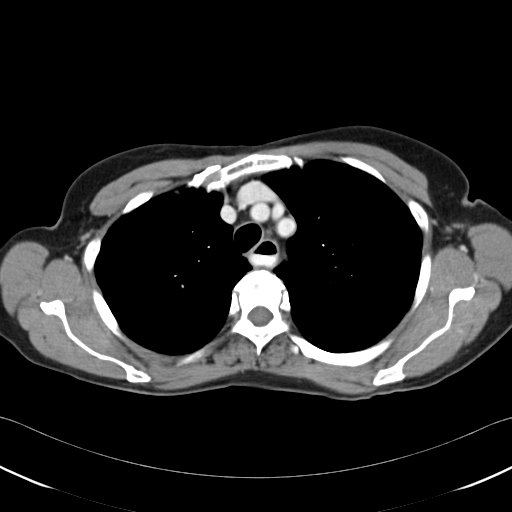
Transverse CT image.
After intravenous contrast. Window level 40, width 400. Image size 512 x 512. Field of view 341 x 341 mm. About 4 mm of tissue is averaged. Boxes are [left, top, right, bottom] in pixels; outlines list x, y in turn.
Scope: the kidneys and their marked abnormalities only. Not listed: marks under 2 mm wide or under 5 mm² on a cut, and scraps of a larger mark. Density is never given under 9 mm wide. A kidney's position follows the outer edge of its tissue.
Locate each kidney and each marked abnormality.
No kidney is on this slice, which lies about 18 cm above the level of the kidneys.